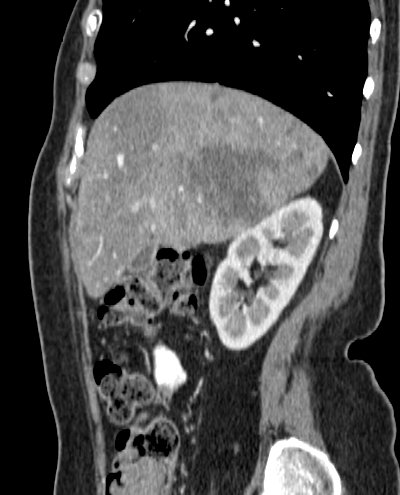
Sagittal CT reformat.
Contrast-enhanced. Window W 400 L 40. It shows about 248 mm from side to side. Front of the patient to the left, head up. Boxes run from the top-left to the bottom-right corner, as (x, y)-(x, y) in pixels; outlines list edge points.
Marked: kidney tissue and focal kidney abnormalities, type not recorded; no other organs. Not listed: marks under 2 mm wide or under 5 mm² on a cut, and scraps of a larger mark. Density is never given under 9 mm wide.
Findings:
Right kidney tissue: outline (297, 198) (315, 198) (318, 201) (317, 203) (321, 206) (322, 210) (323, 234) (319, 246) (315, 250) (313, 261) (309, 265) (306, 275) (298, 285) (291, 299) (283, 308) (277, 318) (277, 321) (272, 325) (271, 328) (245, 350) (230, 350) (224, 345) (219, 336) (217, 329) (211, 319) (208, 304) (211, 285) (216, 270) (221, 261) (227, 257) (229, 247) (235, 239) (244, 232) (247, 232) (258, 225) (263, 220) (266, 220) (276, 210) (283, 208) (286, 205) (289, 205) (292, 201).
No focal lesion is recorded in the right kidney on this cut.